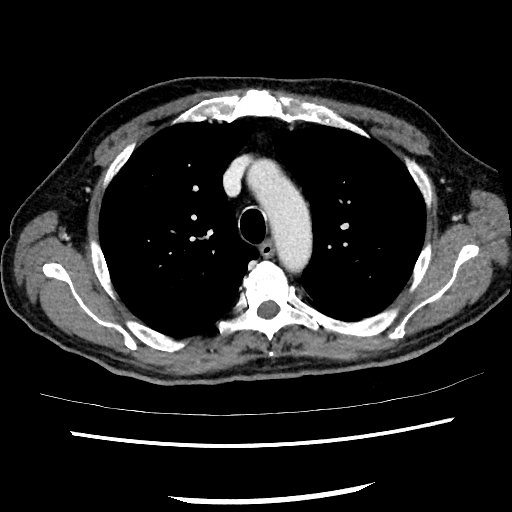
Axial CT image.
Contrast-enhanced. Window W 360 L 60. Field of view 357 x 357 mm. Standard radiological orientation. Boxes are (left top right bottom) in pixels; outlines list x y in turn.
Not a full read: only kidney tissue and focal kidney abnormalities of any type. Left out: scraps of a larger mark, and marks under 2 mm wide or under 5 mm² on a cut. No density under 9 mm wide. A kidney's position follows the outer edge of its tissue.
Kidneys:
This slice is about 18 cm above the level of the kidneys and shows no kidney.